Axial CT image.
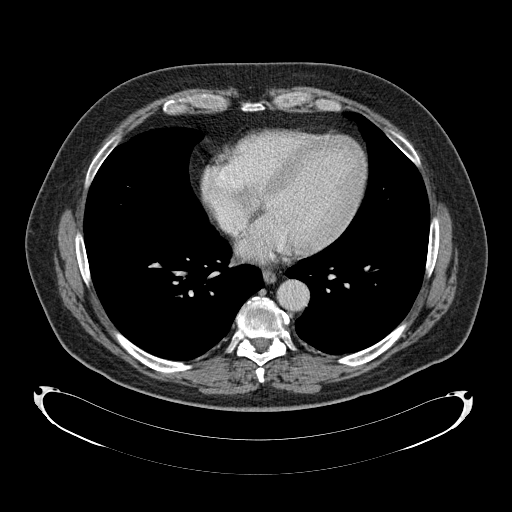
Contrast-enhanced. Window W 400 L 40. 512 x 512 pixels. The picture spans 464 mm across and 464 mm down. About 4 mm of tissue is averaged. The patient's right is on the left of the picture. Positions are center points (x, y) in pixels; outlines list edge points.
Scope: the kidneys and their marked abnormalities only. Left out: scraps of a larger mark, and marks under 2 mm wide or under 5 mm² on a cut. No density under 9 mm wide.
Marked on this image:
This slice is about 10 cm above the level of the kidneys and shows no kidney.